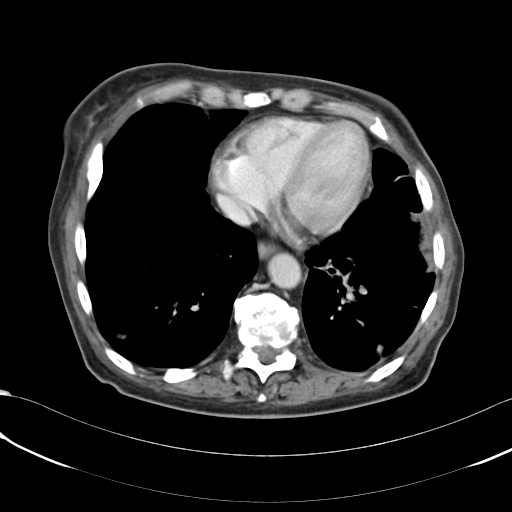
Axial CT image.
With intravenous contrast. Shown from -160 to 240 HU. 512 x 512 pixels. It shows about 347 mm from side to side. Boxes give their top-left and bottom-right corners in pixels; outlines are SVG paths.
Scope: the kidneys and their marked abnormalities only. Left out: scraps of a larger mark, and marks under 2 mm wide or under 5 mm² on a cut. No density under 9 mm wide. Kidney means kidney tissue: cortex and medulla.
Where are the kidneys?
The slice lies above the level of the kidneys, by about 5 cm; no kidney tissue is cut.
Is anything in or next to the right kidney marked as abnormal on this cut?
No.
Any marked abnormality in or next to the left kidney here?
No.